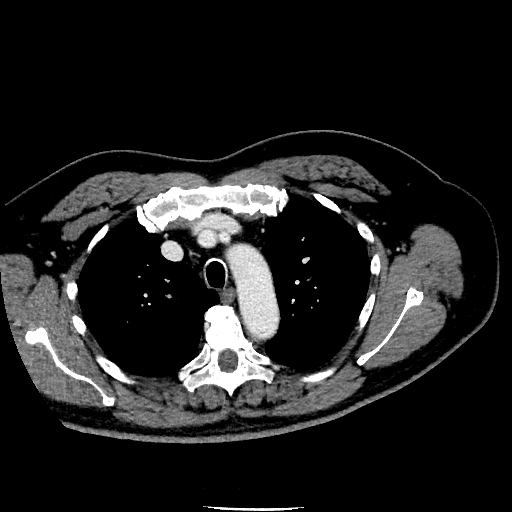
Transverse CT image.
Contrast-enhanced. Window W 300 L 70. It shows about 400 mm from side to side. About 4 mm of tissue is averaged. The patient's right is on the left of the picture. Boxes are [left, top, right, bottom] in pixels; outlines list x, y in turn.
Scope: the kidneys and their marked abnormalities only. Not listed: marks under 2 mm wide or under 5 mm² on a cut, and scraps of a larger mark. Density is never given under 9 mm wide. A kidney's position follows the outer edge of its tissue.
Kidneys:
The slice lies above the level of the kidney, by about 18 cm; no kidney tissue is cut.